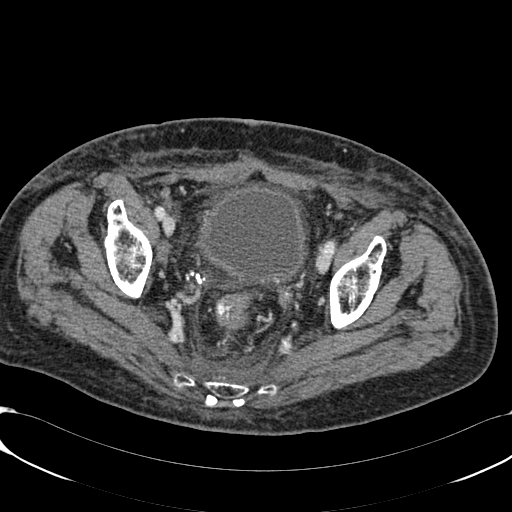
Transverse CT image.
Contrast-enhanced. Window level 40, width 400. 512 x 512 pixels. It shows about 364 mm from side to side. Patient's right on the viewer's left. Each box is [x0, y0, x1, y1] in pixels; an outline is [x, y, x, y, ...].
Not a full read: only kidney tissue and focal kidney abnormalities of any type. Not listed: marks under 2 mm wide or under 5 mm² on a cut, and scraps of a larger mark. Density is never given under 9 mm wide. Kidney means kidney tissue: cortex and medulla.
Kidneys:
This slice is about 12 cm below the level of the kidneys and shows no kidney.